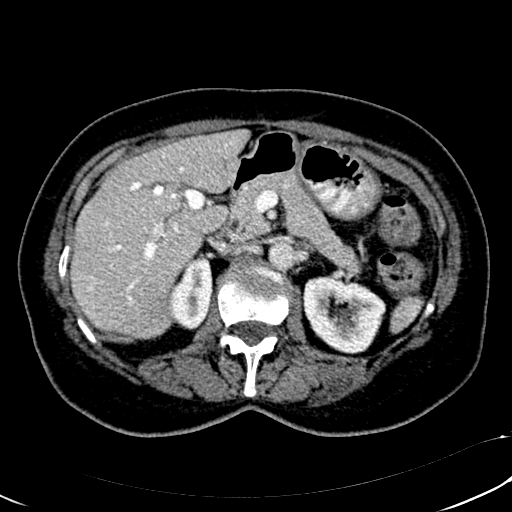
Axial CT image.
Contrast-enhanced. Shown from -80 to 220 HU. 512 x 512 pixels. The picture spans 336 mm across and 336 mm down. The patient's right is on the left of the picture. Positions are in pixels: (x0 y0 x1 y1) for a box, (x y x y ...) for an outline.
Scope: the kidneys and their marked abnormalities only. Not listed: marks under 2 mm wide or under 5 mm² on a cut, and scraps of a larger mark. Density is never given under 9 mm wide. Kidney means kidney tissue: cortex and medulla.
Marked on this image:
The right renal parenchyma is at (169 256 215 331); the slice crosses its upper third. Left kidney (302 275 388 355); the slice crosses its upper third.
No focal abnormality is marked in either kidney on this image.